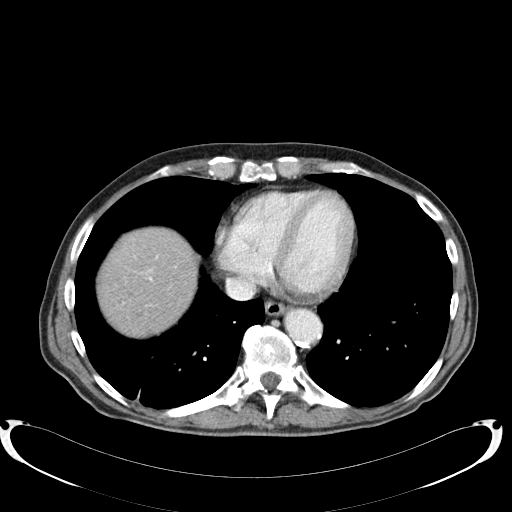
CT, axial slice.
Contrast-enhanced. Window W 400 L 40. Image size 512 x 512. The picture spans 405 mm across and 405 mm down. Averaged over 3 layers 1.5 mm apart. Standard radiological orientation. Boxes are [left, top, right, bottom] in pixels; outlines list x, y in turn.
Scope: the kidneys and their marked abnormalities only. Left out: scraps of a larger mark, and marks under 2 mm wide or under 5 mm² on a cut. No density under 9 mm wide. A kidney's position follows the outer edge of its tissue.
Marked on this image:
No kidney is on this slice, which lies about 9 cm above the level of the kidney.